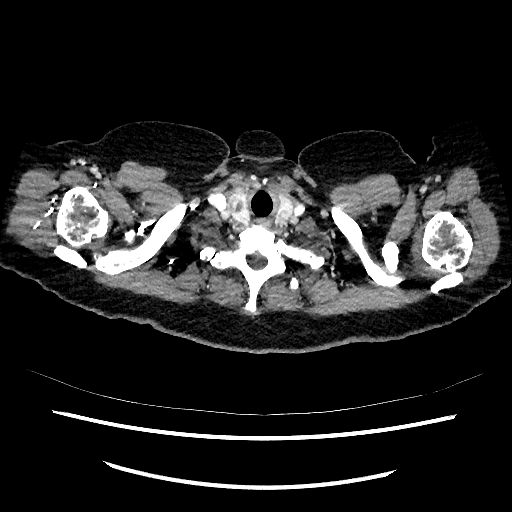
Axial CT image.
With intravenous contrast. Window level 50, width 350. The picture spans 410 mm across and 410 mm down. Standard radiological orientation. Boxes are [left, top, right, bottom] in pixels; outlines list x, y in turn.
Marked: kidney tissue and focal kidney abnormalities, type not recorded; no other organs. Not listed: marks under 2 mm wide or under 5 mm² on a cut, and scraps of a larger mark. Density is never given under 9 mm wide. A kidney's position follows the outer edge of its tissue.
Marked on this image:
No kidney is on this slice, which lies roughly 25 cm above the level of the kidneys.